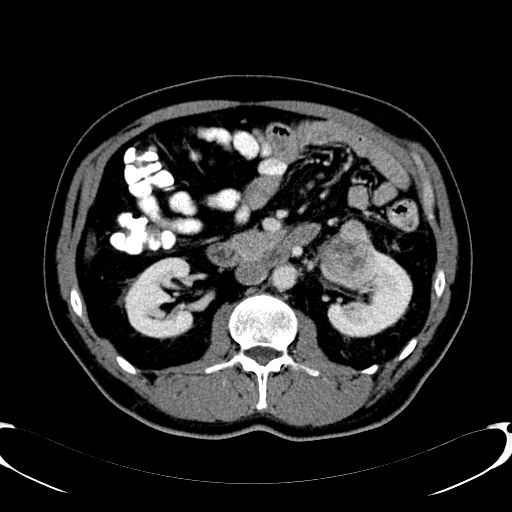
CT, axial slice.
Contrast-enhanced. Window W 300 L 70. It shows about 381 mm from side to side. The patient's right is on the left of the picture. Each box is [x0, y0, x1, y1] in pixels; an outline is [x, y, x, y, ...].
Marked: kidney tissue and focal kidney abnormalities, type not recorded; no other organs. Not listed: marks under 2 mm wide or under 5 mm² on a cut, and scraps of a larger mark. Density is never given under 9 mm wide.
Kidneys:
Right kidney tissue: [123, 256, 194, 339], at the level of its middle third. Left kidney tissue: outline [375, 250, 393, 259, 405, 272, 409, 274, 413, 286, 411, 300, 407, 308, 397, 321, 386, 329, 365, 338, 354, 338, 346, 336, 337, 331, 329, 323, 328, 307, 331, 304, 340, 304, 349, 307, 355, 303, 359, 303, 360, 301, 367, 301, 369, 299, 373, 292, 372, 291, 357, 292, 355, 289, 362, 286, 373, 273, 377, 263], at the level of its middle third.
| Finding and side | Description | Size on this cut | Attenuation | Position |
|---|---|---|---|---|
| focal lesion, left kidney | anteromedial part | 51 x 44 mm | mean about 90 HU, darker than the nearby kidney tissue (about 135 HU) | outline [352, 220, 360, 221, 368, 230, 376, 252, 377, 264, 373, 274, 368, 281, 363, 286, 357, 289, 341, 287, 329, 281, 321, 273, 320, 263, 318, 259, 318, 249, 320, 244, 336, 234, 345, 223] |
No focal abnormality is marked in the right kidney on this image.